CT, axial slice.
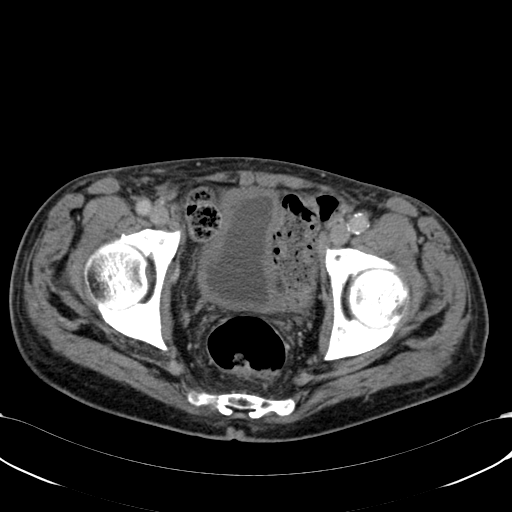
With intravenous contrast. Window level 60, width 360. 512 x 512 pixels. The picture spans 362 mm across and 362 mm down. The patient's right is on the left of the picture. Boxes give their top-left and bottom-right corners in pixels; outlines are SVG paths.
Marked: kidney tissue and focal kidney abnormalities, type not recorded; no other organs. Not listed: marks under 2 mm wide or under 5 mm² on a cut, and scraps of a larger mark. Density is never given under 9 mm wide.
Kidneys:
No kidney is on this slice, which lies roughly 14 cm below the level of the kidneys.